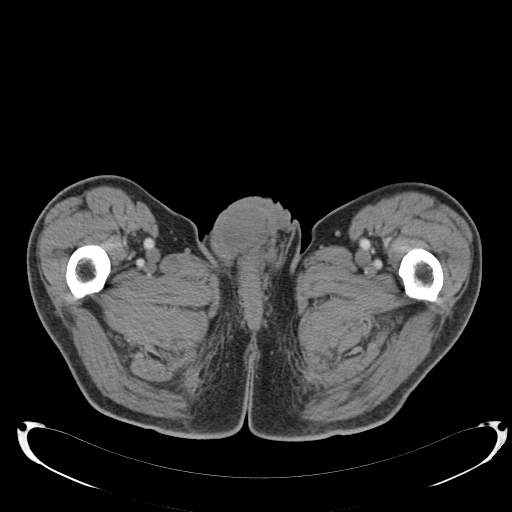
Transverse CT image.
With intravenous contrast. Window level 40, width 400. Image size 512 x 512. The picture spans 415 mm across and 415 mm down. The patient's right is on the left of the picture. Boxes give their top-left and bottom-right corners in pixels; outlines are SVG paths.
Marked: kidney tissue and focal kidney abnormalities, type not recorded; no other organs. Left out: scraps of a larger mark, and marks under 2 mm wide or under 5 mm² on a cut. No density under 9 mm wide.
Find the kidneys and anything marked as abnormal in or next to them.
This slice is about 25 cm below the level of the kidneys and shows no kidney.